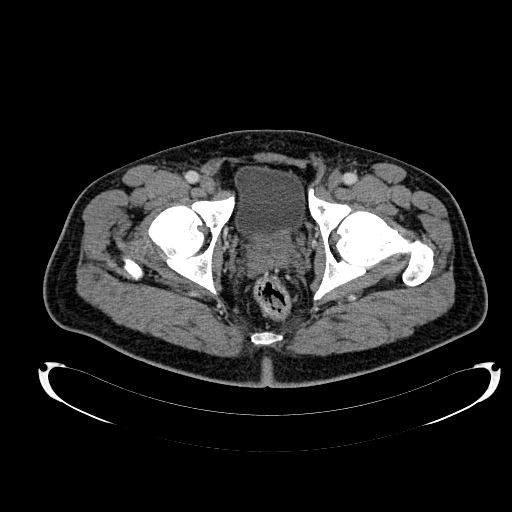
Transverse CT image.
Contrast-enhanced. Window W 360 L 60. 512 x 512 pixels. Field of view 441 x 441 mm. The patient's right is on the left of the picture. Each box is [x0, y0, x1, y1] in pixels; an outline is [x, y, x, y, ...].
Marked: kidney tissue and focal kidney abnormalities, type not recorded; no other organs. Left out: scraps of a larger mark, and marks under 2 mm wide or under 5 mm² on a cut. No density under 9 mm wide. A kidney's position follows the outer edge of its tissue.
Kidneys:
No kidney is on this slice, which lies roughly 16 cm below the level of the kidneys.